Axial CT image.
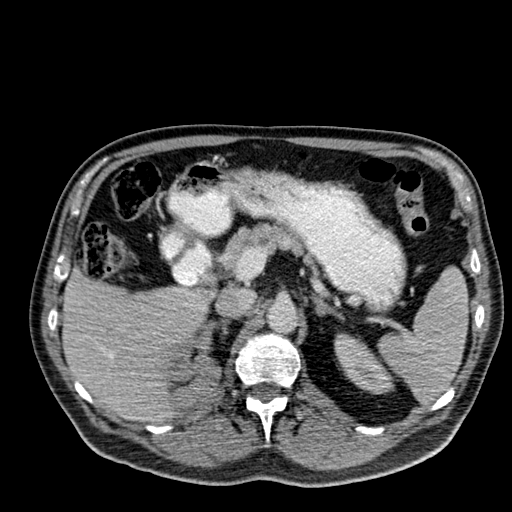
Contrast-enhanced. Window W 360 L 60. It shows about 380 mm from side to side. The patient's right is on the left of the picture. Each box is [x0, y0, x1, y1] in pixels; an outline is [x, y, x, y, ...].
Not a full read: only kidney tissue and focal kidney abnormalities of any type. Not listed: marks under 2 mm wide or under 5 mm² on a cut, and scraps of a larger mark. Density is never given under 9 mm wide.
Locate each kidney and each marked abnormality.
No right kidney on this image. Left kidney tissue: outline [340, 334, 354, 337, 366, 347, 386, 371, 392, 383, 391, 389, 380, 394, 374, 394, 358, 387, 347, 376, 339, 362, 335, 351, 335, 341, 337, 336]; the slice crosses its upper pole.
The left kidney shows no marked lesion here.